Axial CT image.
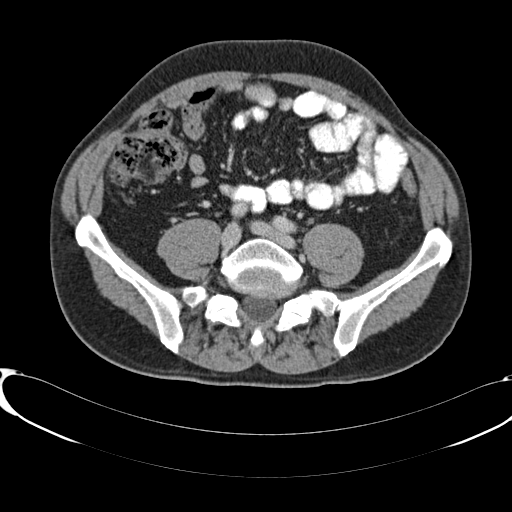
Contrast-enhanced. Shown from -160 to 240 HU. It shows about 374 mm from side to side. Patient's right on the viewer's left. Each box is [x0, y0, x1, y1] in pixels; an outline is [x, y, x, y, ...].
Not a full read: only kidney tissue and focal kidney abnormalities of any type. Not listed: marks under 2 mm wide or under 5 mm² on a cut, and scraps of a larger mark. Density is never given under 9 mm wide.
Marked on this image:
No kidney is on this slice, which lies about 6 cm below the level of the kidneys.